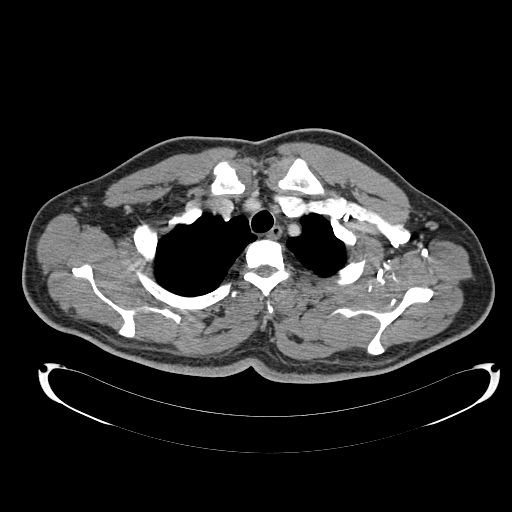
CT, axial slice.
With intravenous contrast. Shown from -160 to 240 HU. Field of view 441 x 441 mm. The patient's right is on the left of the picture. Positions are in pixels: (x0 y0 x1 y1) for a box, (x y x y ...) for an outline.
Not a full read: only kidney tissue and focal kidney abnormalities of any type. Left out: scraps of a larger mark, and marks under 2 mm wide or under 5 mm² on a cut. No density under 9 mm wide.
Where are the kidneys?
This slice is about 22 cm above the level of the kidneys and shows no kidney.
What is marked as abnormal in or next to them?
None.